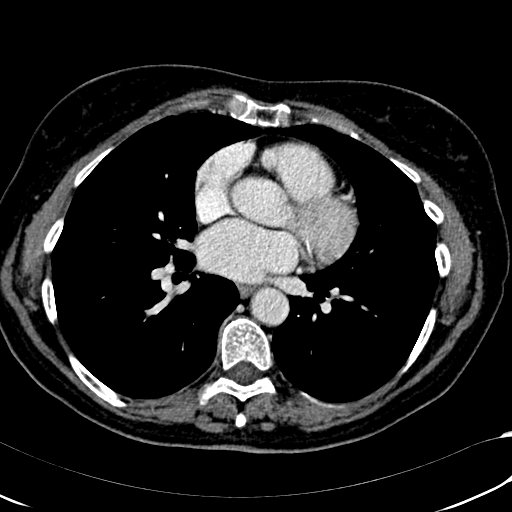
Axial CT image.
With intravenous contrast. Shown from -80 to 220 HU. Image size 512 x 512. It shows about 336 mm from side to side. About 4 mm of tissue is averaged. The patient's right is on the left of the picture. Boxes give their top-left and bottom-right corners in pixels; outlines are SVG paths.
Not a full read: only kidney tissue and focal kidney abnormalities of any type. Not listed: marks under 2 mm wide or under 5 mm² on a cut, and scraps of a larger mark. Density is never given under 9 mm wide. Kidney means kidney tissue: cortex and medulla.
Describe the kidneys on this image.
No kidney is on this slice, which lies roughly 11 cm above the level of the kidneys.